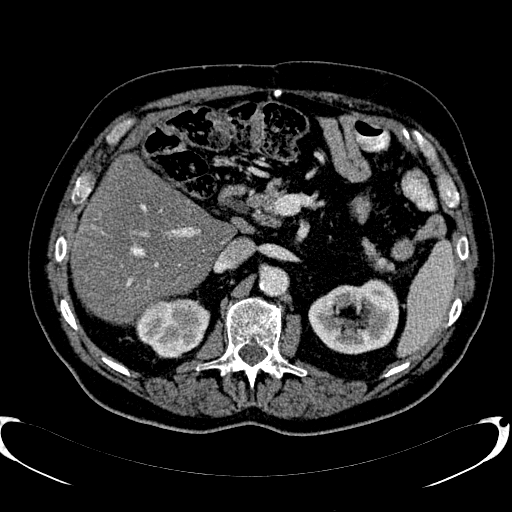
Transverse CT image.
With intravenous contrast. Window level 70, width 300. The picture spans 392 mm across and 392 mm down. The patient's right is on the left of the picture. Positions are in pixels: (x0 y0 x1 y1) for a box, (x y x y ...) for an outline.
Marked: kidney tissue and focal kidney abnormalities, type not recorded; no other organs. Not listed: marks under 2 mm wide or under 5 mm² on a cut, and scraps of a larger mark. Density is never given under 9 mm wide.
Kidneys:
Right kidney tissue: (134 297 211 359); the slice crosses its upper pole. Left kidney (307 278 400 356).
No focal abnormality is marked in either kidney on this image.